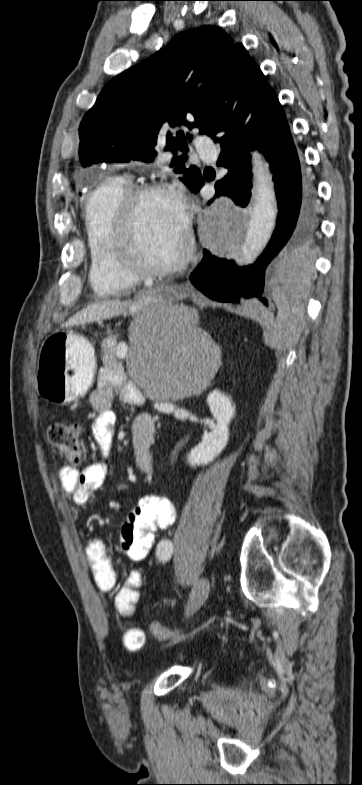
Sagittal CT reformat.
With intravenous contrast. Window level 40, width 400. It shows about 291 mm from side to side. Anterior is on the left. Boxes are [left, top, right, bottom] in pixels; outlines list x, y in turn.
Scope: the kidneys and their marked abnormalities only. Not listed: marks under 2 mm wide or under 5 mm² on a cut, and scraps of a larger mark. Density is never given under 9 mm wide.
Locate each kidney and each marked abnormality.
Left kidney tissue: outline [218, 391, 222, 392, 225, 396, 228, 396, 235, 406, 235, 413, 232, 416, 231, 426, 229, 428, 228, 442, 224, 446, 224, 450, 221, 452, 221, 454, 211, 463, 207, 465, 188, 465, 187, 456, 190, 454, 190, 451, 202, 440, 203, 435, 214, 428, 217, 423, 208, 404, 209, 394, 211, 392].
The left kidney shows no marked focal abnormality here.